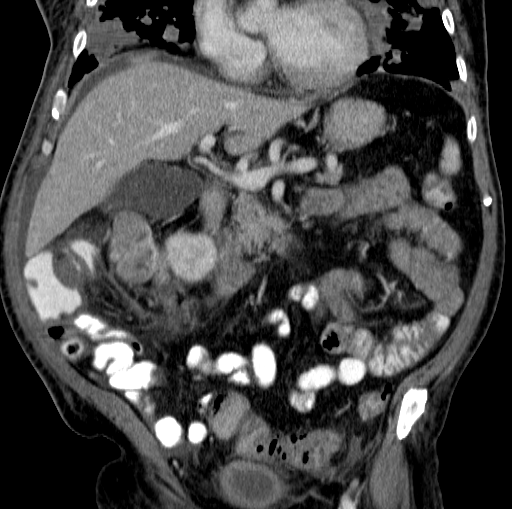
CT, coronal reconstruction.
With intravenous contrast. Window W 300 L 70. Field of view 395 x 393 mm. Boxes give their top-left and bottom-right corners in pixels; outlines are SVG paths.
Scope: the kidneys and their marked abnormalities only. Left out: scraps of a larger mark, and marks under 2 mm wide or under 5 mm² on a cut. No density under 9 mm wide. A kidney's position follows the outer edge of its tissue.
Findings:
Right kidney tissue: outline M178 232L201 234L210 239L217 254L216 263L211 266L210 261H207L199 257L176 258L171 255L161 253L157 250L154 244L155 243L161 244L165 241V239Z. No left kidney on this image.
Focal lesion of the right kidney, 94 by 67 mm, outline M118 212H139L146 218L148 224L152 227L153 237L156 241L154 244L160 253L170 254L175 257H201L206 260L212 261L211 265L213 268L206 272L205 278L199 280H179L183 282V285L176 287L182 290L174 291L176 292H186L188 297L174 303L177 305L183 307H191V310L188 313H158L159 309L151 305V303L146 301L145 297L141 294H144L147 291L146 290L128 289L122 282L124 278L122 276L114 274L115 272L112 266L114 261L111 259L109 251V243L111 242L109 238L112 236L109 232L112 230L113 227L112 218Z; average density 65 HU, lower than the kidney tissue beside it (about 105 HU). Focal lesion of the right kidney, 38 by 12 mm, outline M143 314L172 315L178 317V319L186 326L175 327L172 329L157 328L152 325H154L156 324L155 323L147 321L145 319L137 315H142Z; on this cut it lies apart from the kidney tissue, which it reaches on other slices; about 5 HU inside.
Impression: two separate marked areas on this image, the largest 94 by 67 mm on the right.